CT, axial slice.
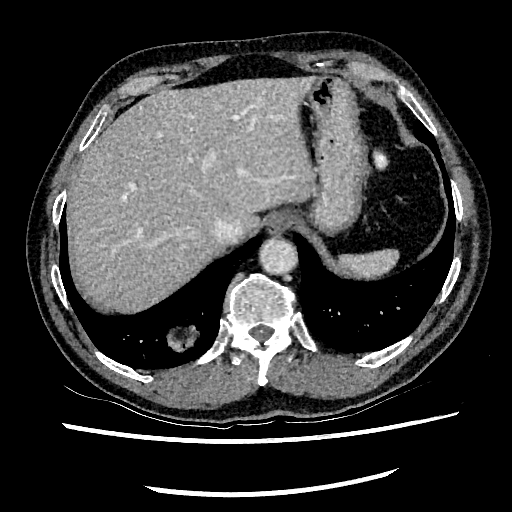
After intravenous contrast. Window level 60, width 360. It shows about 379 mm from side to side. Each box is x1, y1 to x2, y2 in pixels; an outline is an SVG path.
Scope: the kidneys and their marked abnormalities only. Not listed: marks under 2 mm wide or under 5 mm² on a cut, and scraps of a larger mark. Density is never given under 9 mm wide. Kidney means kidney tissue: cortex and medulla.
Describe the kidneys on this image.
The slice lies above the level of the kidneys, by roughly 4 cm; no kidney tissue is cut.